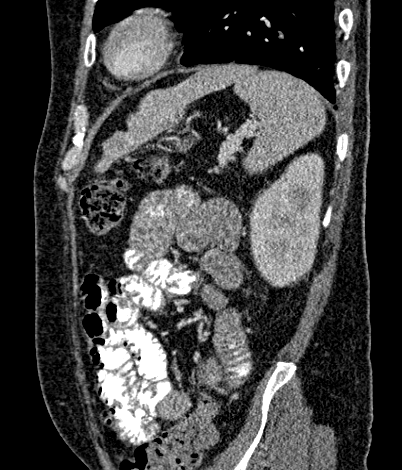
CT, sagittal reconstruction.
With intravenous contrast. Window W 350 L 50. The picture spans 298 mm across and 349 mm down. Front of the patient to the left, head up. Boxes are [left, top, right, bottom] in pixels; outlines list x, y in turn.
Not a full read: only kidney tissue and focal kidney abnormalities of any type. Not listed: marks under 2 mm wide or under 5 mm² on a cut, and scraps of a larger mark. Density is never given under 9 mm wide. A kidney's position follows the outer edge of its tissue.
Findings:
Left kidney tissue: outline [307, 155, 315, 155, 322, 158, 324, 167, 321, 198, 320, 232, 319, 240, 316, 246, 314, 264, 310, 271, 303, 277, 301, 281, 293, 284, 288, 288, 279, 289, 270, 285, 266, 281, 263, 273, 255, 264, 250, 241, 252, 205, 258, 195, 267, 190, 277, 179, 287, 172, 289, 164, 293, 161, 293, 159].
No lesion is recorded in the left kidney on this cut.